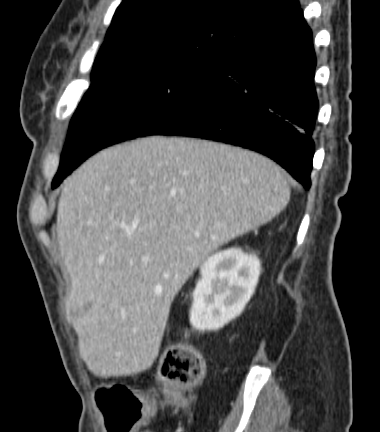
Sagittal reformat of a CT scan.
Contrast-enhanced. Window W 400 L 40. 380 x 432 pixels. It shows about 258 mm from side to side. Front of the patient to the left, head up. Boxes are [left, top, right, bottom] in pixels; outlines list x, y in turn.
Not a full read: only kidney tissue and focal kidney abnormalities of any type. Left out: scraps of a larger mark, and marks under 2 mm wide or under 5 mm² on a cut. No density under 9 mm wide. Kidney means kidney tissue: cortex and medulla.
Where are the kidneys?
The right renal parenchyma is at [188, 246, 261, 332].
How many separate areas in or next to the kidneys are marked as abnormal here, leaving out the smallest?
None.
The right kidney shows no marked focal lesion here.